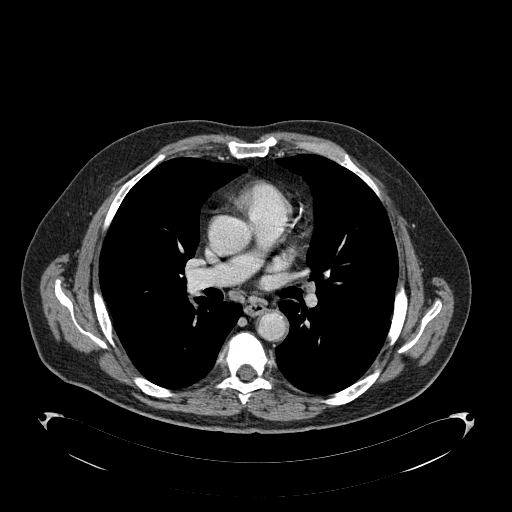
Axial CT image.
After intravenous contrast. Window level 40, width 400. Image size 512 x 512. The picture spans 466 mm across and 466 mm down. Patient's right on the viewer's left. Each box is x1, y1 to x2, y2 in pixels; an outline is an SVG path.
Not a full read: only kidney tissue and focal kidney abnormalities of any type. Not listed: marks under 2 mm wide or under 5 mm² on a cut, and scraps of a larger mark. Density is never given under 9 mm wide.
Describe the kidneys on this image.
This slice is roughly 18 cm above the level of the kidneys and shows no kidney.